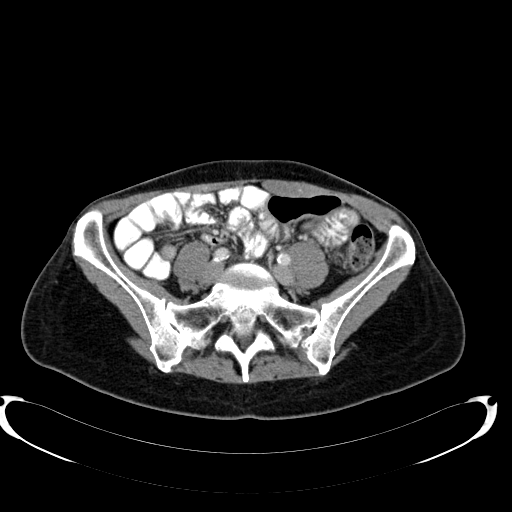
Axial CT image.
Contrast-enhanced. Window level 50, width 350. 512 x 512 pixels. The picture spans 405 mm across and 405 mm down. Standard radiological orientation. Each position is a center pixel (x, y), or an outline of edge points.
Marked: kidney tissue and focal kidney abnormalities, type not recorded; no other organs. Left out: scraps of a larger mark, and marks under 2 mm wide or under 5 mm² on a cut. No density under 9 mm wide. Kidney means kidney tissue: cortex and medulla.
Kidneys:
The slice lies below the level of the kidney, by roughly 7 cm; no kidney tissue is cut.